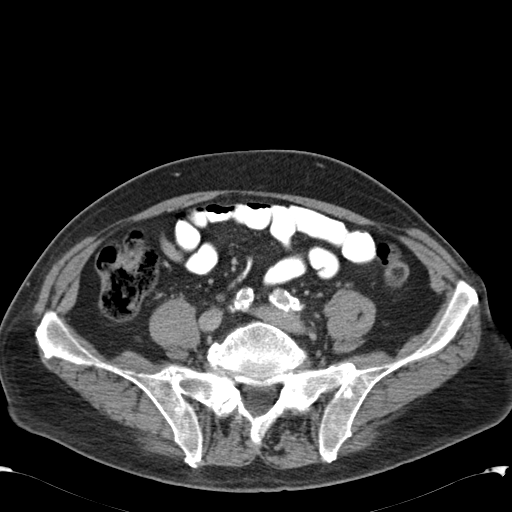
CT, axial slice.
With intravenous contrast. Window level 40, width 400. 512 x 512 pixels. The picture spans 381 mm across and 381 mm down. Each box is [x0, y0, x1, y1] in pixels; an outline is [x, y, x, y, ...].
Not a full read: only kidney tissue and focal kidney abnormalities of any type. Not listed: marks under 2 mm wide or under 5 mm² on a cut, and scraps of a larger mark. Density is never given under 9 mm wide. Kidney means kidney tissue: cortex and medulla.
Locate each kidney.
The slice lies below the level of the kidneys, by roughly 7 cm; no kidney tissue is cut.
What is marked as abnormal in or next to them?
None.